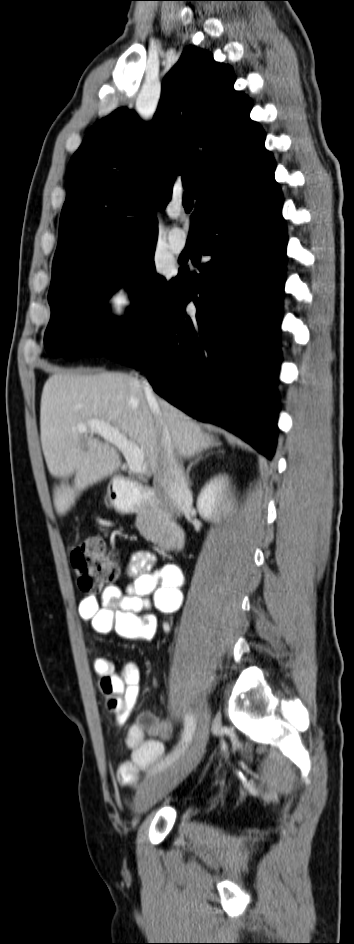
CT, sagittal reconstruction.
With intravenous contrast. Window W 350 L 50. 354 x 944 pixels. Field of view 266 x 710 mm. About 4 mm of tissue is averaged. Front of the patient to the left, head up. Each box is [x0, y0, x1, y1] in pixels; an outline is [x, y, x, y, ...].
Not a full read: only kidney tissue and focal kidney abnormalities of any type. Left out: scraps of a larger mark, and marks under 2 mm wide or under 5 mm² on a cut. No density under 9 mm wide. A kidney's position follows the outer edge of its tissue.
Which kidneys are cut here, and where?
Right kidney tissue: [195, 475, 233, 522].
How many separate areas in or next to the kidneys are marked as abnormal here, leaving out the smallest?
None.
The right kidney shows no marked abnormality here.